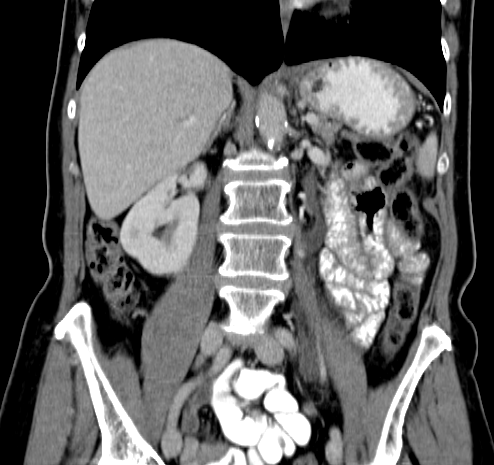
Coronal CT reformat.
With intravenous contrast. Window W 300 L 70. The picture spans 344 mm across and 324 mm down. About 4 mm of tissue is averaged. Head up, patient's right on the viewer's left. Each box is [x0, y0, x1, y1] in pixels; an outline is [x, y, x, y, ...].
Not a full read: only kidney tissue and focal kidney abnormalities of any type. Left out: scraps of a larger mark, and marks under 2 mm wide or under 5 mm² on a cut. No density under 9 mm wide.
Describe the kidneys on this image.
The right renal parenchyma is at [118, 161, 208, 277]. No left kidney on this image.
No lesion is recorded in the right kidney on this cut.